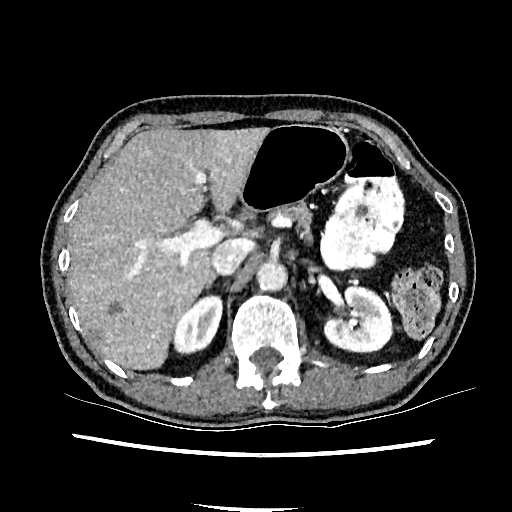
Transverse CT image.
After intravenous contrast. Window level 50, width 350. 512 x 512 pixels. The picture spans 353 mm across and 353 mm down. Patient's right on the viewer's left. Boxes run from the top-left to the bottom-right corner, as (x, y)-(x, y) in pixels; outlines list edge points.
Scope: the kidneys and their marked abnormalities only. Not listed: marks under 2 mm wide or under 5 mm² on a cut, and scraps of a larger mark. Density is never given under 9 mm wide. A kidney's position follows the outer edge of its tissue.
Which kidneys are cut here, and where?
Right kidney tissue: (172, 295)-(225, 354), cut through its upper third. The left renal parenchyma is at (323, 284)-(394, 355), at the level of its middle third.
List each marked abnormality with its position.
No lesion is recorded in either kidney on this cut.